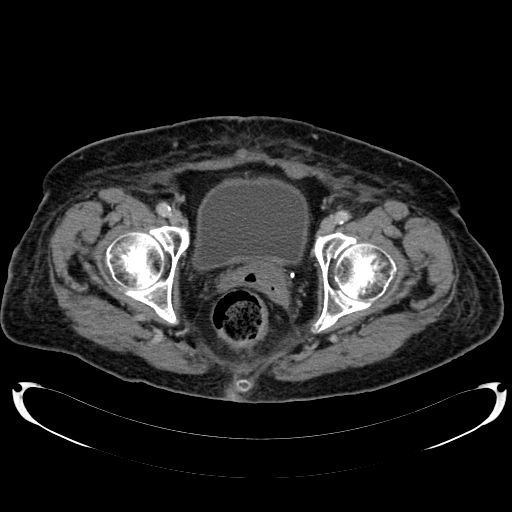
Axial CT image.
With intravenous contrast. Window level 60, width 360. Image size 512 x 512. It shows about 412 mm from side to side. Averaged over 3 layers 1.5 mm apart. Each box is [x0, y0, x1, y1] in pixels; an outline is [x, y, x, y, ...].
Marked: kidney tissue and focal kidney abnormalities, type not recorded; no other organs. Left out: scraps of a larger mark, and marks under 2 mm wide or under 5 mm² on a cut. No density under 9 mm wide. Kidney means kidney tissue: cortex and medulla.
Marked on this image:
No kidney is on this slice, which lies roughly 15 cm below the level of the kidneys.